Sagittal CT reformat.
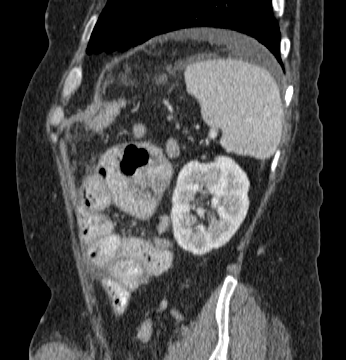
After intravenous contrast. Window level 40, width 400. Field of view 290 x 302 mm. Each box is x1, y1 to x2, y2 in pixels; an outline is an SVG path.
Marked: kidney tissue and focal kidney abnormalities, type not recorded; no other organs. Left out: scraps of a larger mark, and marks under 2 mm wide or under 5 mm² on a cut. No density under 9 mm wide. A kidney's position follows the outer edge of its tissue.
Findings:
Left kidney tissue: outline M221 156L232 159L246 174L249 183L248 209L246 217L232 238L222 247L219 249H212L204 256H193L190 252H187L182 249L176 239L174 238L171 218L174 188L176 187L180 171L183 169L186 163H189L191 161H198L200 163H209Z.